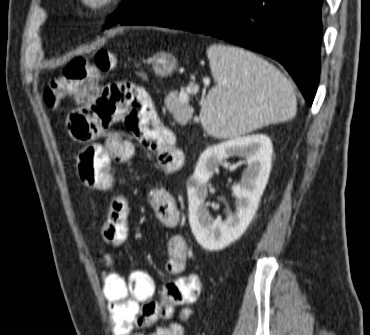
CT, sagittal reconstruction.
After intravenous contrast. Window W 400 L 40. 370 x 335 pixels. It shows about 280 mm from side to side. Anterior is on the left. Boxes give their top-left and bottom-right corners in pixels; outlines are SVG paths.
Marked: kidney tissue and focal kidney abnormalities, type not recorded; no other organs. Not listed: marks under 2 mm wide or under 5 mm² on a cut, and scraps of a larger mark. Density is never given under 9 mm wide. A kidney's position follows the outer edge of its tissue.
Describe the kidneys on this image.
Left kidney tissue: outline M244 135H265L271 139L273 148L271 172L269 174L265 188L260 197L258 209L255 213L254 219L248 225V228L243 233V235L234 243L224 248L222 251H205L195 239L192 229L190 227L189 199L188 191L185 184L187 182L190 184L192 183L193 182L189 180V177L192 175L195 169V165L198 161V158L207 147L223 143L228 139H235Z.
Lesion of the left kidney, at x1=187 y1=179 x2=194 y2=185; only its edge is cut here.